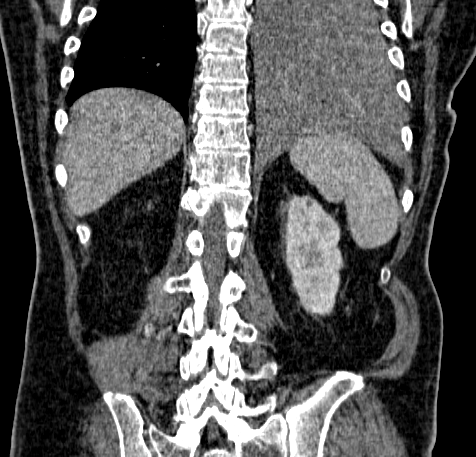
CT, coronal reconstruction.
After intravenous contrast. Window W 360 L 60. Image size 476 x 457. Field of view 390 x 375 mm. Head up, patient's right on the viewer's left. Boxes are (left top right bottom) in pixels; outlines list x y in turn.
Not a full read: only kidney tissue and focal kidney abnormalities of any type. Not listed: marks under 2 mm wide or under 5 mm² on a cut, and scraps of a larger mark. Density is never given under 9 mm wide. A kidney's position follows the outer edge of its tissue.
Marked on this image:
The right kidney is not seen on this cut. Left kidney tissue: (283 194 346 318).
| Finding | Site and notes | Size | Density | Location |
|---|---|---|---|---|
| focal lesion, left kidney | smaller than 5 mm in this plane | - | - | (301 211 306 217) |
| focal lesion, left kidney | upper pole | 6 by 4 mm | - | (305 198 313 208) |